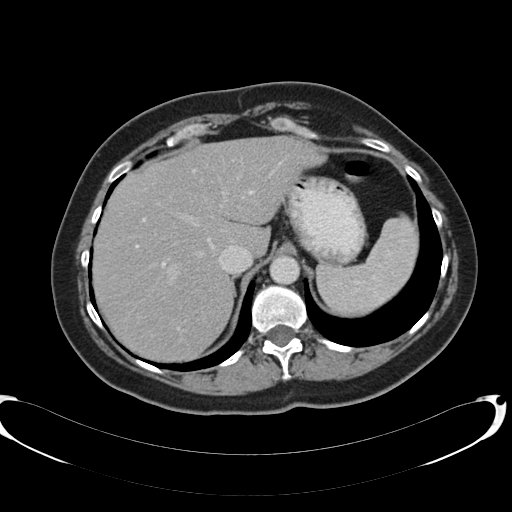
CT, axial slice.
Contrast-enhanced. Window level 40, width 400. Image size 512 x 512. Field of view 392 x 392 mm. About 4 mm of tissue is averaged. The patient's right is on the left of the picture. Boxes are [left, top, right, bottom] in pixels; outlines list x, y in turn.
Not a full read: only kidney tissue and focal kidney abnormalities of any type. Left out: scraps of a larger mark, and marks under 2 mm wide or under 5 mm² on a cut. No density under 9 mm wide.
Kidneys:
This slice is less than 3 cm above the level of the kidneys and shows no kidney.